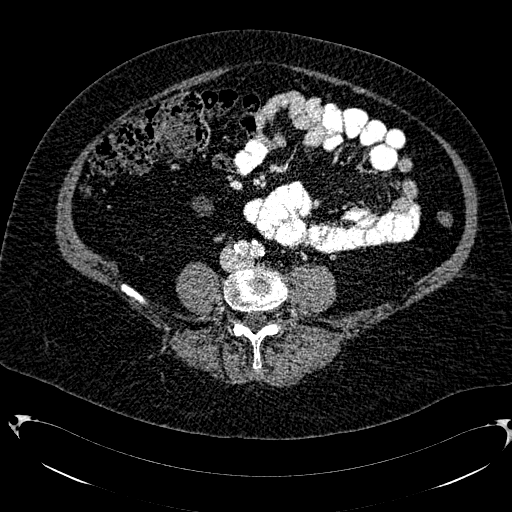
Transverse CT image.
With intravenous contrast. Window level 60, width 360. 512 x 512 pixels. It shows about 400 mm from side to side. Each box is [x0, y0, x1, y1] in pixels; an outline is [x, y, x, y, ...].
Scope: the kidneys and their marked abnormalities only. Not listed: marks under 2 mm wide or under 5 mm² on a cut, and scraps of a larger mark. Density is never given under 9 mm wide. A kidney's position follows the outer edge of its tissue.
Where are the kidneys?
No right kidney tissue is outlined on this cut, only the abnormality. No left kidney on this image.
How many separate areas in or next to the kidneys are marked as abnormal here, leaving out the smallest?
One.
Right renal abnormality, at [194, 197, 213, 216]; only its edge is cut here.